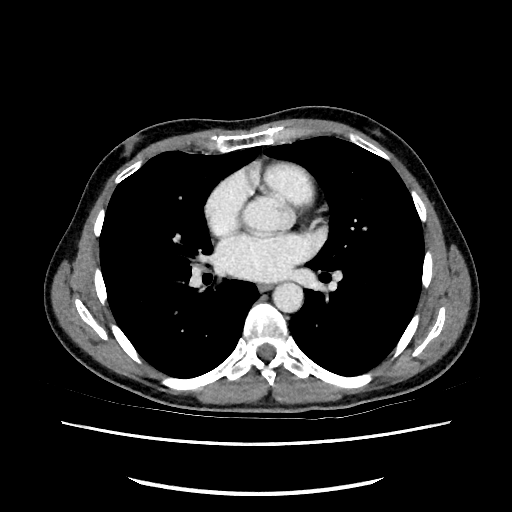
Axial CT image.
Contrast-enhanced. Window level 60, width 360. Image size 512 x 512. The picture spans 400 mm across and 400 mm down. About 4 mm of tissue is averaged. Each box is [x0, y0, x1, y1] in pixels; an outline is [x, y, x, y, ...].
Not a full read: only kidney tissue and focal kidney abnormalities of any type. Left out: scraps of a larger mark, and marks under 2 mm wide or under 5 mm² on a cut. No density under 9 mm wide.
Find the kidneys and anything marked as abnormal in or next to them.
This slice is roughly 14 cm above the level of the kidneys and shows no kidney.